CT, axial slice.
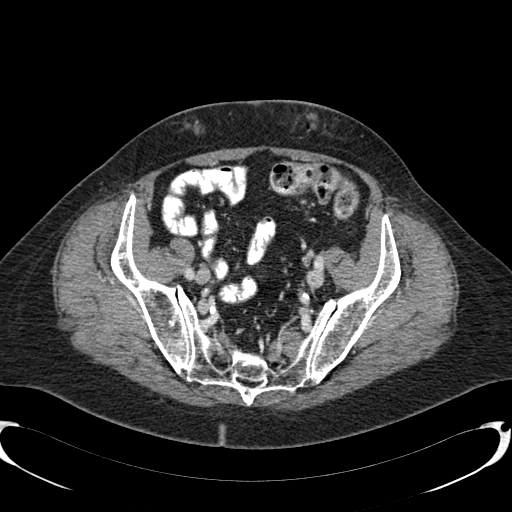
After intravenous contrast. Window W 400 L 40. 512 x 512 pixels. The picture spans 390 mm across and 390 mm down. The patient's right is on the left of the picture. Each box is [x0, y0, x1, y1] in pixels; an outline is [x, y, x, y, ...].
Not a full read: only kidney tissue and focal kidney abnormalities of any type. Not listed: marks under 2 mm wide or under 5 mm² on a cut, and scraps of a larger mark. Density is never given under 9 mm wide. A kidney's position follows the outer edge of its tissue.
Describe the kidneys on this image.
This slice is roughly 9 cm below the level of the kidney and shows no kidney.